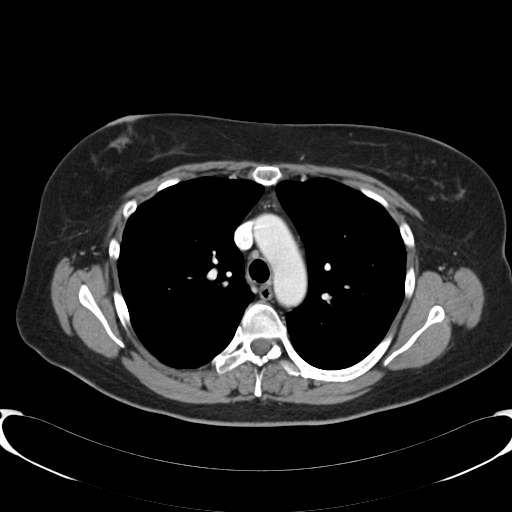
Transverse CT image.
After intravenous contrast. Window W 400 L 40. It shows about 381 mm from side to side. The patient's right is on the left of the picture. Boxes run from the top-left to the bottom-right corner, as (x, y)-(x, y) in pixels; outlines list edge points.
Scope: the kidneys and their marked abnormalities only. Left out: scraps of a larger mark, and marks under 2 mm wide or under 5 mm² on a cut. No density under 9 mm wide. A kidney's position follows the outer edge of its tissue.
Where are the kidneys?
No kidney is on this slice, which lies about 20 cm above the level of the kidneys.
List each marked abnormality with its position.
None.